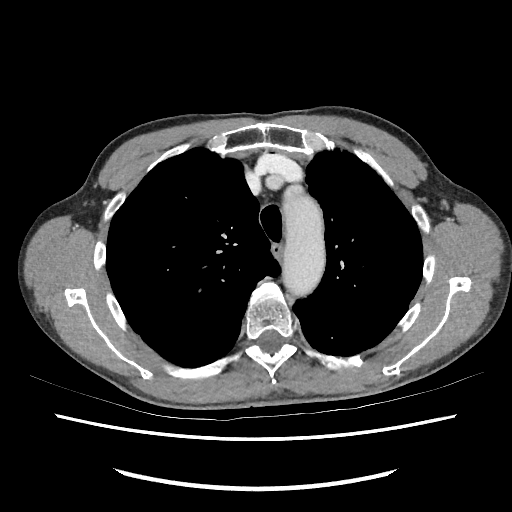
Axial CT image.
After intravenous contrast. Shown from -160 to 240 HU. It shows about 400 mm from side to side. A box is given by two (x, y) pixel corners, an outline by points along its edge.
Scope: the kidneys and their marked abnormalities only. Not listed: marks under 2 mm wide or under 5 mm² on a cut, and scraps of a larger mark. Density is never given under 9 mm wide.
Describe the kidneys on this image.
This slice is roughly 20 cm above the level of the kidneys and shows no kidney.